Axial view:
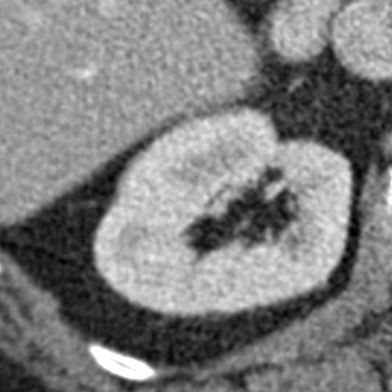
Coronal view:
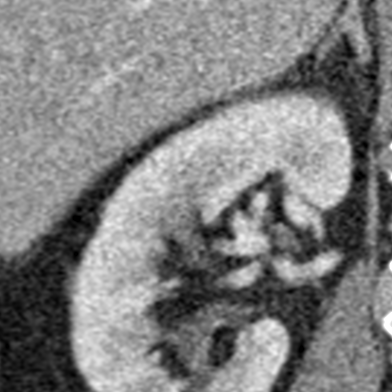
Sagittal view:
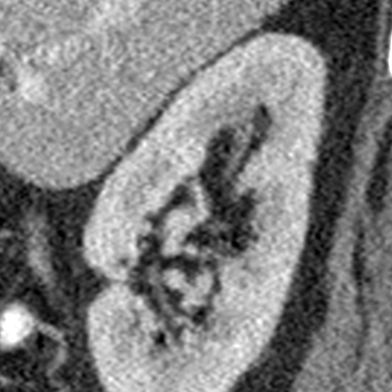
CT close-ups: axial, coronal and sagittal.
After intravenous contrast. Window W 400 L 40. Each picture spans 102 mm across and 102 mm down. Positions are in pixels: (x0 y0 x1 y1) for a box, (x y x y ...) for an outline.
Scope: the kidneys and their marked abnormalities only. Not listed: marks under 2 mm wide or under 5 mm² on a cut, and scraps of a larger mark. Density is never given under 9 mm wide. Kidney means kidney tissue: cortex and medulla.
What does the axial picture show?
Right kidney tissue: outline (242 110 266 118 273 125 278 142 316 141 334 149 347 161 350 167 353 178 353 197 350 201 350 217 347 221 347 239 338 262 325 282 311 293 294 296 262 309 251 309 247 312 216 312 212 315 191 318 174 314 167 315 132 303 117 295 103 280 94 262 94 231 131 162 151 142 178 127 205 116 220 116).
No focal abnormality is marked in the right kidney on this image.
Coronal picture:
Right kidney tissue: in two parts, outline (280 96 310 96 333 106 341 116 348 131 352 162 351 177 342 198 330 208 318 209 275 175 268 174 234 199 196 208 175 222 171 226 170 234 155 269 156 304 152 318 158 332 158 341 152 357 159 367 175 380 184 384 185 391 92 391 74 363 74 352 70 344 73 273 99 229 105 207 138 161 160 146 195 130 230 107) and outline (264 321 283 324 289 335 286 359 270 391 187 391 202 387 230 363 247 340 252 325) (cut off by the picture's edge).
No focal lesion is recorded in the right kidney on this cut.
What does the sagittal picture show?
Right kidney tissue: outline (274 33 291 34 310 43 320 52 326 64 321 86 324 109 312 166 312 202 304 231 303 252 282 317 265 348 227 391 106 391 103 380 93 361 85 325 92 306 107 288 108 284 82 250 85 230 100 195 114 171 167 108 207 67 225 56 234 47 253 38).
No focal lesion is recorded in the right kidney on this cut.